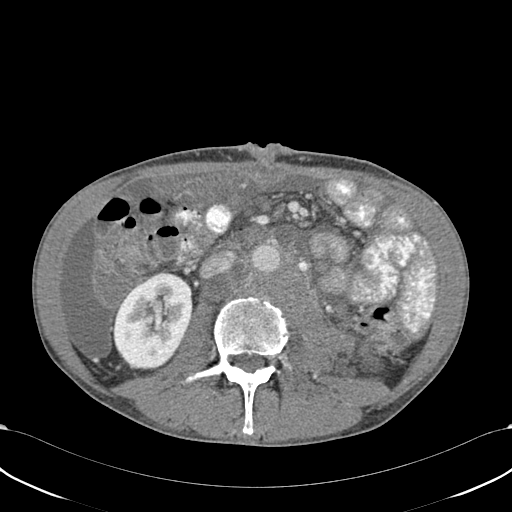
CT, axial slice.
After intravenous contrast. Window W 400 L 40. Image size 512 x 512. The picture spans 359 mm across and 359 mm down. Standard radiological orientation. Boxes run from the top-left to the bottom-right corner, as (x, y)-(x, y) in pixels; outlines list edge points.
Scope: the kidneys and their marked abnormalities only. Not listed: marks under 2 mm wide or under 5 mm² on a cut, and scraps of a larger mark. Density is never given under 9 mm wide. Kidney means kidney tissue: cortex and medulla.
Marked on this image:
Right kidney (112, 271)-(194, 370). The left kidney is absent.
No lesion is recorded in the right kidney on this cut.